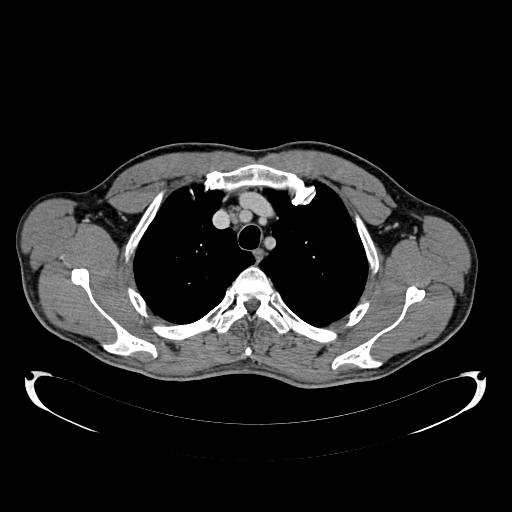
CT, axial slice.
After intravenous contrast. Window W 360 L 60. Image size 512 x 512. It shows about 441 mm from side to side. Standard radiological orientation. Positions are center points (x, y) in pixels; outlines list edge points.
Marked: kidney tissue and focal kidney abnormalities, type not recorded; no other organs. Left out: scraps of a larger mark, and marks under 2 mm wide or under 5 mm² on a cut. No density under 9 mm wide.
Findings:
This slice is about 24 cm above the level of the kidneys and shows no kidney.